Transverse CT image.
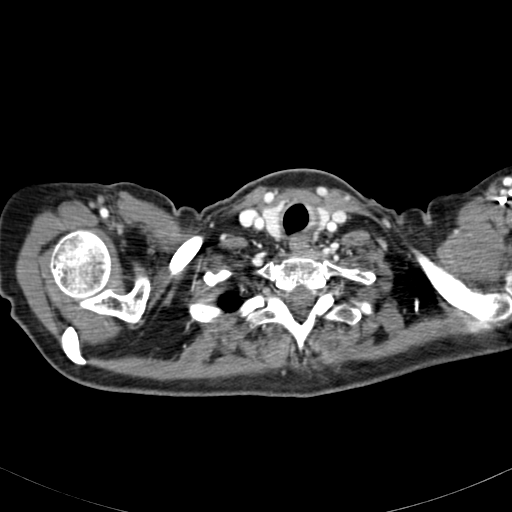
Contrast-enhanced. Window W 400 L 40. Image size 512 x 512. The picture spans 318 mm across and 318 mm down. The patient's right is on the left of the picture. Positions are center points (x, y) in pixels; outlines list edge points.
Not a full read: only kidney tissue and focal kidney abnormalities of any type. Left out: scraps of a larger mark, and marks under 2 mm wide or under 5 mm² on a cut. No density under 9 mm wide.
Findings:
This slice is roughly 25 cm above the level of the kidneys and shows no kidney.